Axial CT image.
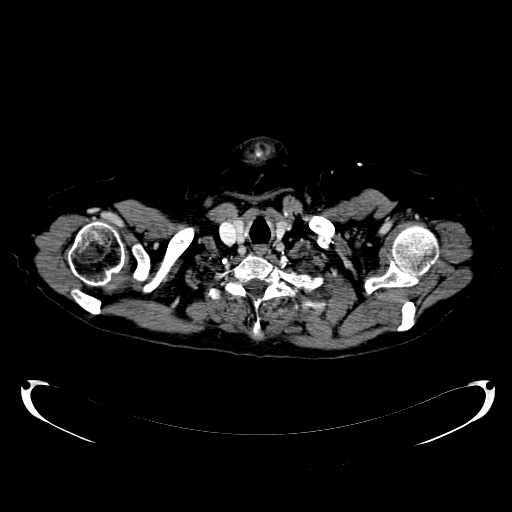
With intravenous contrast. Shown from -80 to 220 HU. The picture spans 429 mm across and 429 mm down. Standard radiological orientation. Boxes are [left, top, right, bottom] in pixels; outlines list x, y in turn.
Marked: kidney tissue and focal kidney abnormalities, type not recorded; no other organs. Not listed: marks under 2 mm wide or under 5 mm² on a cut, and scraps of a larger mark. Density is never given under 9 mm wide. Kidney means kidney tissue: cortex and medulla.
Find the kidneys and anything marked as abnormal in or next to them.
This slice is about 24 cm above the level of the kidney and shows no kidney.